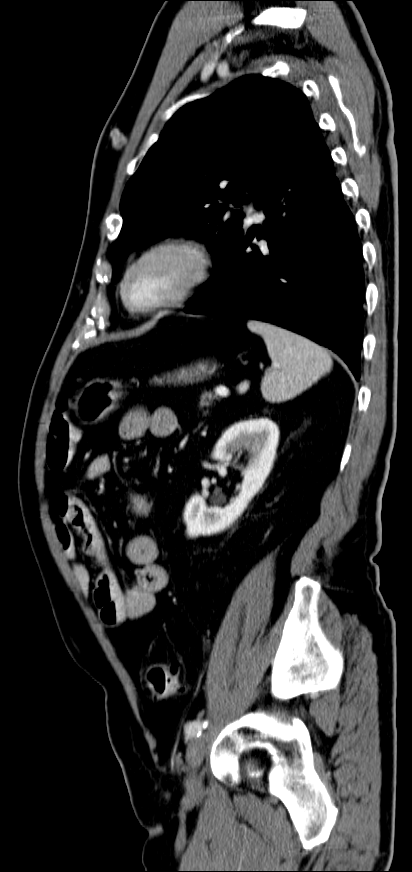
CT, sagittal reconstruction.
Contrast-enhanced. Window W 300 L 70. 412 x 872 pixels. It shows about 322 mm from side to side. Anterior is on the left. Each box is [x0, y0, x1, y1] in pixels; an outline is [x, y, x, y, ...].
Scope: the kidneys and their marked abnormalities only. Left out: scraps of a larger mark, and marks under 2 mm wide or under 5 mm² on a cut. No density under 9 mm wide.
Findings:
Left kidney tissue: [182, 417, 281, 539].
No lesion is recorded in the left kidney on this cut.